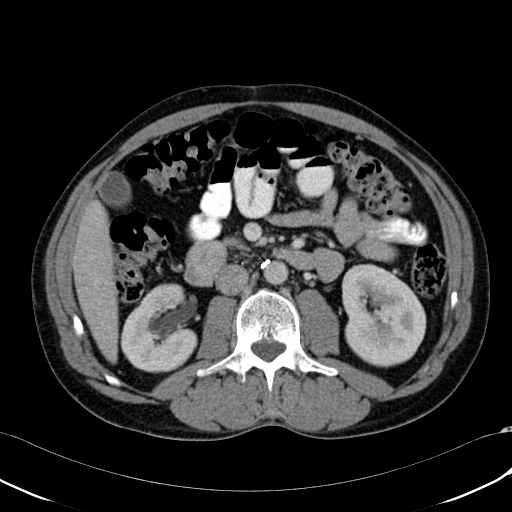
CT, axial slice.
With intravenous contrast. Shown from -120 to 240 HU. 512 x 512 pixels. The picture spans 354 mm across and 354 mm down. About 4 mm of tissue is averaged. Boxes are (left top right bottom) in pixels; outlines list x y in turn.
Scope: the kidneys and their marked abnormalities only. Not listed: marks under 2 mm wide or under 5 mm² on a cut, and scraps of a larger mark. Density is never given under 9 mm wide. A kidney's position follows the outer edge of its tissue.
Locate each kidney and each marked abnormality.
Right kidney tissue: outline (164 284 174 284 181 286 183 291 183 299 179 304 176 304 175 300 172 300 171 307 166 307 162 311 157 311 152 316 147 330 155 335 153 340 154 345 156 347 162 345 169 335 175 334 182 330 190 330 195 333 196 346 191 355 182 364 172 370 142 370 136 368 137 367 130 361 121 347 121 339 123 336 125 323 134 310 141 305 145 297 156 287), cut through its mid portion. Left kidney tissue: outline (358 265 377 266 398 277 415 294 426 313 427 326 423 340 415 353 409 359 402 363 392 366 377 366 362 359 352 350 346 341 345 331 350 320 350 317 343 304 342 282 347 271 353 266).
No abnormality is recorded in either kidney on this cut.